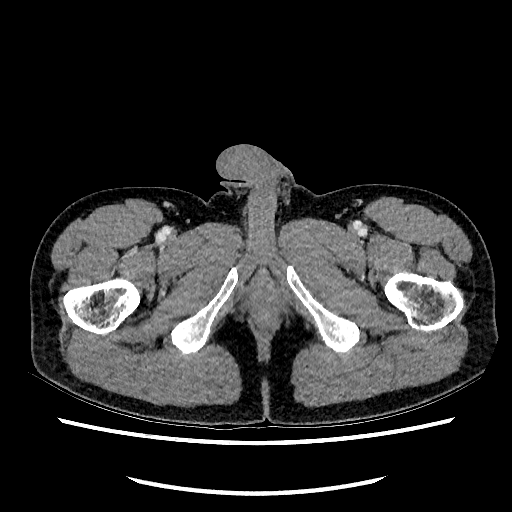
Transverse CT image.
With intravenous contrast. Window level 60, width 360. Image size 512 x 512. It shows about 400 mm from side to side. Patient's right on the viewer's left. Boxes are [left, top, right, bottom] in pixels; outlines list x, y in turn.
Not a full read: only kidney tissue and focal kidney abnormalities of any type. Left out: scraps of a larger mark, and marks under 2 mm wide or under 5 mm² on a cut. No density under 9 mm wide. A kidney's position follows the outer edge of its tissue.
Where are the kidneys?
This slice is roughly 23 cm below the level of the kidneys and shows no kidney.
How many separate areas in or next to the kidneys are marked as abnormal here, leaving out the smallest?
None.